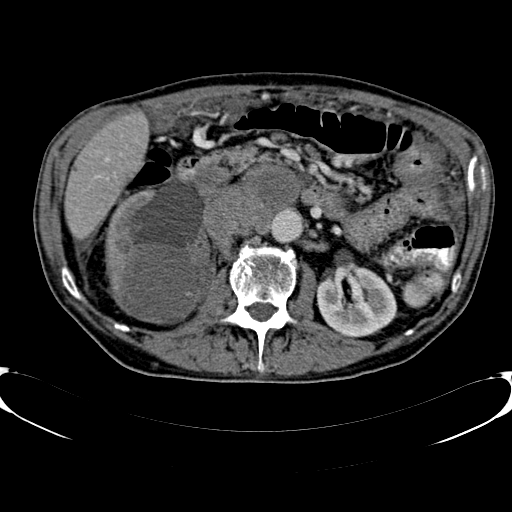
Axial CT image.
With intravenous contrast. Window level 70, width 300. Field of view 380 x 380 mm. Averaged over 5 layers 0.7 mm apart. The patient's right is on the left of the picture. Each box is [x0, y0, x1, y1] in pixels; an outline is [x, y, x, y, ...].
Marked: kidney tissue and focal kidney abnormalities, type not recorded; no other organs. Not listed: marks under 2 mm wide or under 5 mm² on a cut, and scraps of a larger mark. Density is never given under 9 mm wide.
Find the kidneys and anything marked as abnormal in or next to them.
Right kidney tissue: in two parts, outline [140, 191, 154, 191, 155, 193, 152, 201, 142, 209, 128, 225, 130, 239, 132, 243, 136, 245, 127, 256, 123, 267, 123, 293, 126, 304, 130, 311, 127, 312, 114, 297, 109, 281, 106, 252, 108, 242, 108, 228, 113, 213, 116, 211, 120, 203, 124, 199] and [194, 231, 210, 251]. Left kidney [316, 266, 399, 339].
- 74 x 64 mm lesion of the right kidney, outline [147, 243, 175, 246, 184, 249, 188, 249, 197, 244, 203, 244, 208, 250, 212, 259, 210, 283, 203, 300, 195, 309, 178, 322, 171, 324, 162, 324, 148, 320, 143, 320, 135, 317, 126, 305, 123, 294, 124, 262, 131, 250, 138, 245]; mean about 30 HU.
- 15 x 14 mm lesion of the left kidney, anterior part, at [334, 249, 353, 268]; average density 10 HU, close to water in density, hypodense to the adjacent parenchyma (110 HU).